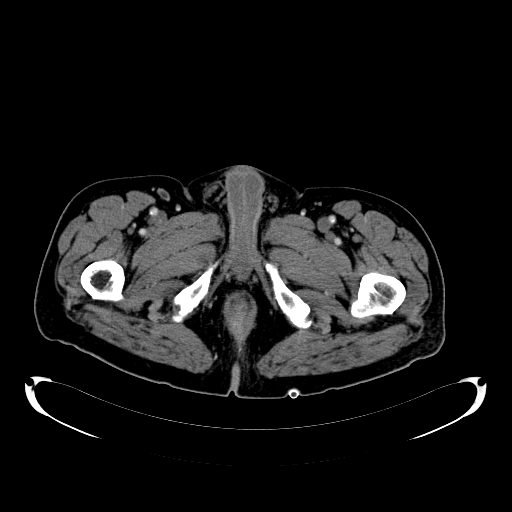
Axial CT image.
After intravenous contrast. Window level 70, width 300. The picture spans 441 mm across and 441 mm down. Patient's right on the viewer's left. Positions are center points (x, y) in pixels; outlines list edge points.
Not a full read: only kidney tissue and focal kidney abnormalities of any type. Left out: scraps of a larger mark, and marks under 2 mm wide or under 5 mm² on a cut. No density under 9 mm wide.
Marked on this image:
The slice lies below the level of the kidneys, by roughly 18 cm; no kidney tissue is cut.